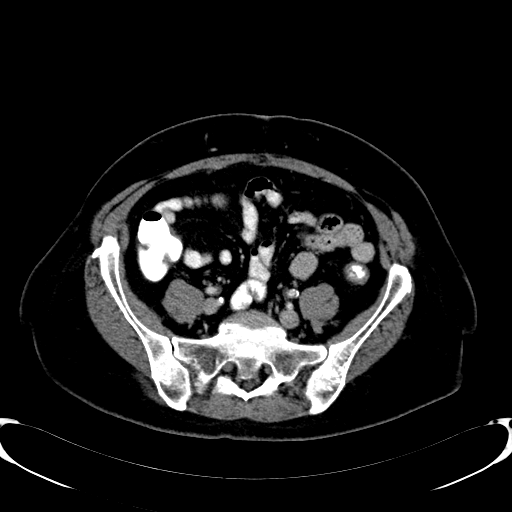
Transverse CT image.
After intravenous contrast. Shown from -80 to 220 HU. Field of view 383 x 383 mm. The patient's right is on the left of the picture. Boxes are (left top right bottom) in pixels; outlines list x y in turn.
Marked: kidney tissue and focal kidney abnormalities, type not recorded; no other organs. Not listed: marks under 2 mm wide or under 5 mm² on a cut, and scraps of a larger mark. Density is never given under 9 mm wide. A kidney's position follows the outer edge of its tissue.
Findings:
This slice is about 6 cm below the level of the kidneys and shows no kidney.